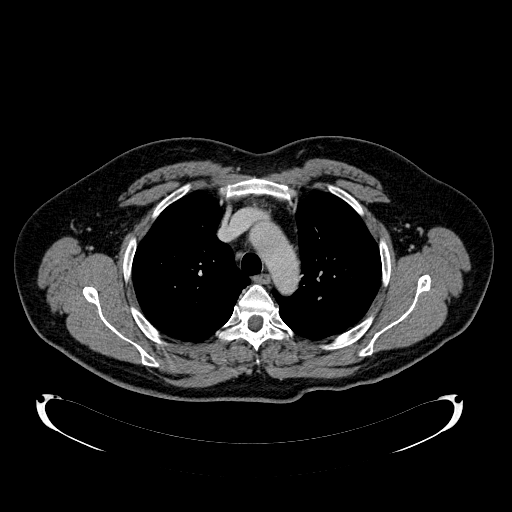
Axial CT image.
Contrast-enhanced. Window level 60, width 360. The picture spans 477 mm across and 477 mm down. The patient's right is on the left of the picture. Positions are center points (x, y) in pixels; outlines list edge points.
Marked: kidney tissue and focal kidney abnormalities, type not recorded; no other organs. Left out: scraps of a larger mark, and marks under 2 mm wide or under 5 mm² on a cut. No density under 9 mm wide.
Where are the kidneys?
No kidney is on this slice, which lies about 20 cm above the level of the kidneys.
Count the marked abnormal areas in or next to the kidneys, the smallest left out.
None.